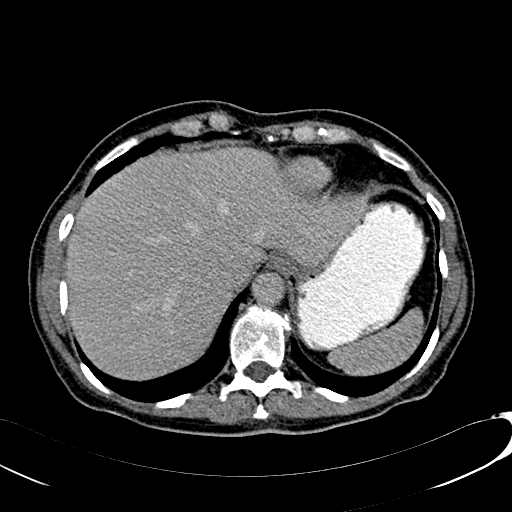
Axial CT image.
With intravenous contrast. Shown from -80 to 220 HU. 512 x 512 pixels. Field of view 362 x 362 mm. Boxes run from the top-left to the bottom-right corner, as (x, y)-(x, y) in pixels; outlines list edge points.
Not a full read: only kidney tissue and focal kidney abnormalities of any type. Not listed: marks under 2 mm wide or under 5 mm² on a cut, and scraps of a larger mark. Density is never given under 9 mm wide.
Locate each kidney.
No kidney is on this slice, which lies less than 3 cm above the level of the kidneys.
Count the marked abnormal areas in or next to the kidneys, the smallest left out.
None.